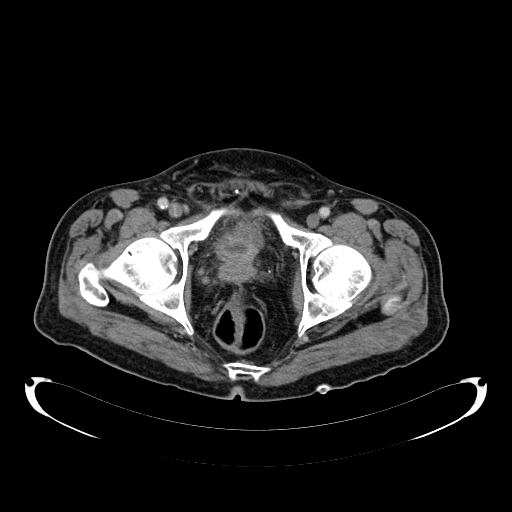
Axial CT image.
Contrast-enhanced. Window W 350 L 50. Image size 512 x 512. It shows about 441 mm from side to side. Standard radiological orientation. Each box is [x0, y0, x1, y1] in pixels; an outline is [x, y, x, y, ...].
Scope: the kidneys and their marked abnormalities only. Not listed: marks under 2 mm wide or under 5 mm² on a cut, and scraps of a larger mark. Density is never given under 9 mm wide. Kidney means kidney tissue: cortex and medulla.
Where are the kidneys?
This slice is roughly 12 cm below the level of the kidneys and shows no kidney.
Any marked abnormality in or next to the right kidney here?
No.
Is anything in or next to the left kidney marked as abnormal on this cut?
No.